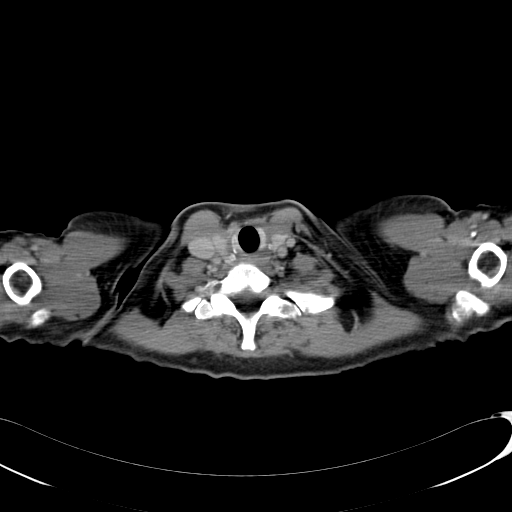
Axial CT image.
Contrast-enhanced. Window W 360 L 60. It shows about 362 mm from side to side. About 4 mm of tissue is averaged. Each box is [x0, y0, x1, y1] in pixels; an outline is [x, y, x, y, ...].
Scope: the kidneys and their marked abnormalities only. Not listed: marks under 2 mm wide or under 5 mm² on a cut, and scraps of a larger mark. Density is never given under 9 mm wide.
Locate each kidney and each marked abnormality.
The slice lies above the level of the kidneys, by roughly 23 cm; no kidney tissue is cut.